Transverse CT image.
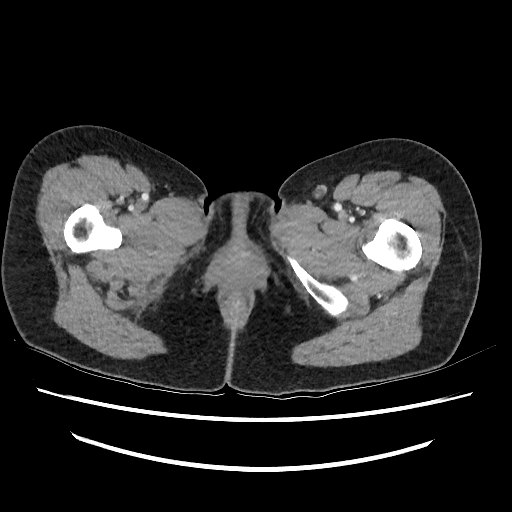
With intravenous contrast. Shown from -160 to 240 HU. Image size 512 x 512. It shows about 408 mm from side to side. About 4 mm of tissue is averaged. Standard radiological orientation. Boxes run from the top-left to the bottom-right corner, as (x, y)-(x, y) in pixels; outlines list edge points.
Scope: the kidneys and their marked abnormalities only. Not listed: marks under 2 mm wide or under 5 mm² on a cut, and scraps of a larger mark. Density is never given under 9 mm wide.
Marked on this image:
The slice lies below the level of the kidneys, by about 26 cm; no kidney tissue is cut.